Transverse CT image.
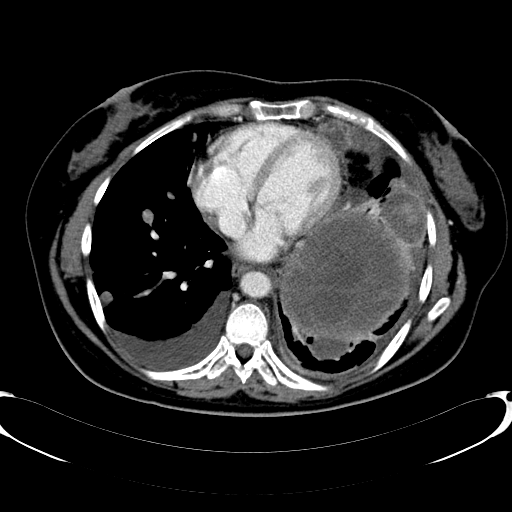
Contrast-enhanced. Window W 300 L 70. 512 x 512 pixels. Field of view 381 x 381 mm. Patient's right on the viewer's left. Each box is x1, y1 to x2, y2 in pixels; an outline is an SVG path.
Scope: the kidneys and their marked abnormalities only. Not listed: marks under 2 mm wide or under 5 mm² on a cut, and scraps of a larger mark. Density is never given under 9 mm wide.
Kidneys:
The slice lies above the level of the kidneys, by about 7 cm; no kidney tissue is cut.